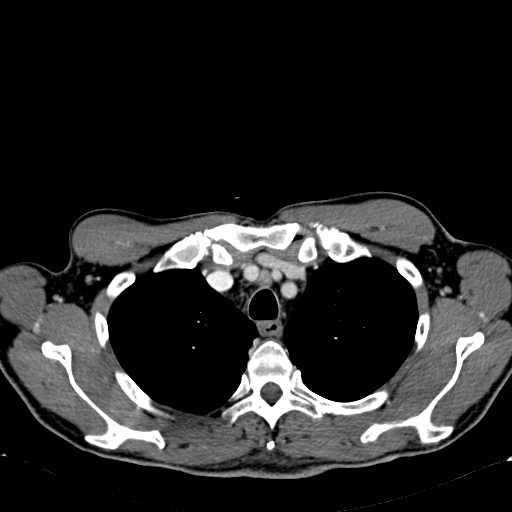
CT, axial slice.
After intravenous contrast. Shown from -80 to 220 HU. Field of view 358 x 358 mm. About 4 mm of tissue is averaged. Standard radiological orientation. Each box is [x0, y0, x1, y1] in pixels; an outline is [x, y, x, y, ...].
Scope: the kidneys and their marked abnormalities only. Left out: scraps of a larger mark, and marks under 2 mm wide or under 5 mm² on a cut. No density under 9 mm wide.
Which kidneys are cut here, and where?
The slice lies above the level of the kidney, by about 22 cm; no kidney tissue is cut.
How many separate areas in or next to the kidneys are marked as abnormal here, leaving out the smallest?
None.